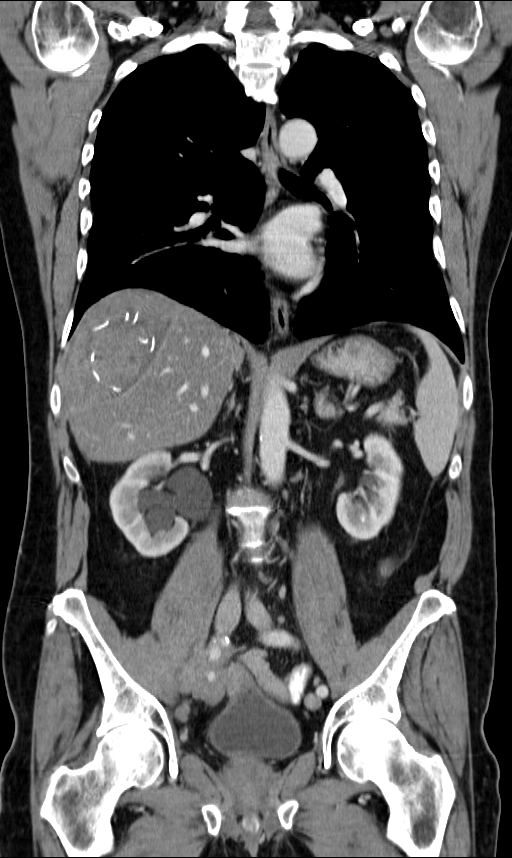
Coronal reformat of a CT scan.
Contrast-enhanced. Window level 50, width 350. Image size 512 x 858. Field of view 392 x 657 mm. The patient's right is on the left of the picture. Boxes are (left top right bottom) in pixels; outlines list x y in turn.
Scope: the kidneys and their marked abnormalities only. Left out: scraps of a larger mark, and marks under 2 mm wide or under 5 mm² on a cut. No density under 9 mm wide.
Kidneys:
Right kidney tissue: outline (156 451 170 453 171 465 170 468 155 474 149 480 148 484 141 492 139 501 140 510 152 529 169 529 174 523 175 519 181 515 188 523 188 532 183 541 168 554 158 558 147 558 140 554 115 522 111 509 111 493 116 484 127 471 129 466 135 460 146 453). Left kidney tissue: outline (374 435 384 437 389 441 400 458 403 470 401 474 398 476 400 478 400 488 392 519 380 530 379 533 373 539 359 541 354 539 342 527 337 517 337 501 338 496 340 494 353 494 356 499 358 499 360 495 365 496 370 492 370 487 374 481 374 479 373 471 367 462 367 456 364 449 364 441 367 437).
Left renal focal abnormality, at (396 473 402 479); seen only at its margin on this cut.
The right kidney shows no marked focal abnormality here.